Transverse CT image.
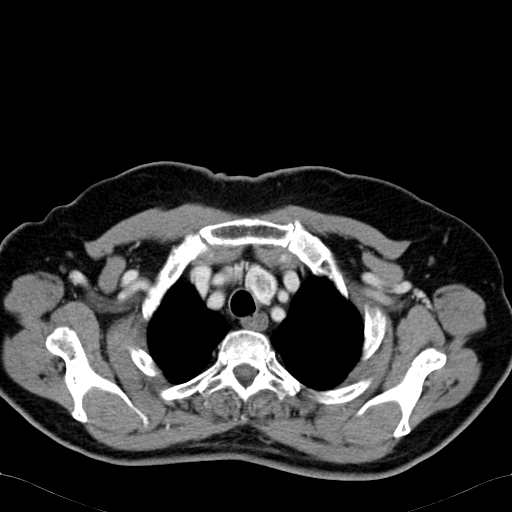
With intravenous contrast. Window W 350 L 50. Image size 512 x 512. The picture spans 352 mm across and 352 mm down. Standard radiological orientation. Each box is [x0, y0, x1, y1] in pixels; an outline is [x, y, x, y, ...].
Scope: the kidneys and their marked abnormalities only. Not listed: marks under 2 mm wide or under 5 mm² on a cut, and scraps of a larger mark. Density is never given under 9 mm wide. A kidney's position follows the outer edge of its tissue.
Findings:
No kidney is on this slice, which lies about 23 cm above the level of the kidney.